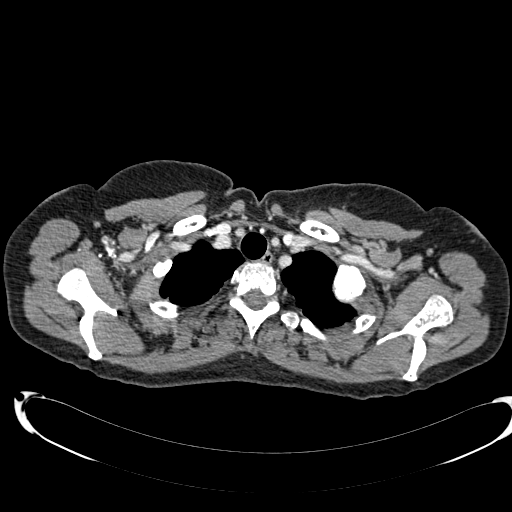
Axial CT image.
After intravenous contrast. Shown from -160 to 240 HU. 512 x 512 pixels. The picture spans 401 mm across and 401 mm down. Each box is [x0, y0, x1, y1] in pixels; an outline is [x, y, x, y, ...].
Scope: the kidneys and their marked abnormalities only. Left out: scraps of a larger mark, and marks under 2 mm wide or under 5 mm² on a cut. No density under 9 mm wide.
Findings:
The slice lies above the level of the kidneys, by roughly 26 cm; no kidney tissue is cut.